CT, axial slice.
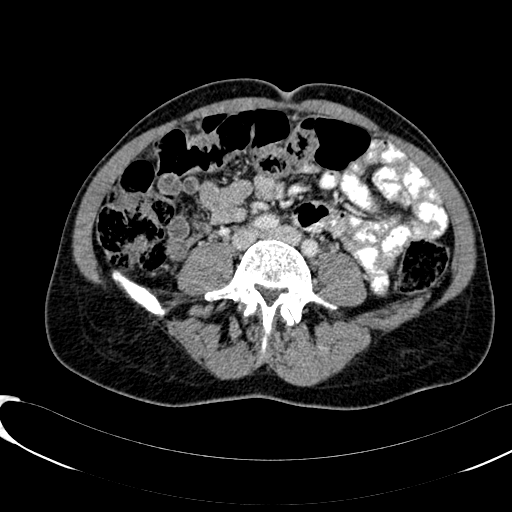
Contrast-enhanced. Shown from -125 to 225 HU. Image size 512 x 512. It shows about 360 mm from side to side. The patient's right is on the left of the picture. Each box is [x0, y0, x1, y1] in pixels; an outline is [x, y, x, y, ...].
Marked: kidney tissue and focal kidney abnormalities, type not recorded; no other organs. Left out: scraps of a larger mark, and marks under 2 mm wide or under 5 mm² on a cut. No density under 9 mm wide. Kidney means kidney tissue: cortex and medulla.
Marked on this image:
This slice is less than 3 cm below the level of the kidneys and shows no kidney.